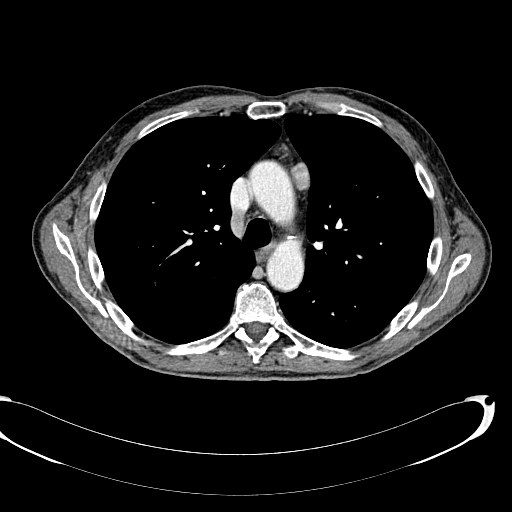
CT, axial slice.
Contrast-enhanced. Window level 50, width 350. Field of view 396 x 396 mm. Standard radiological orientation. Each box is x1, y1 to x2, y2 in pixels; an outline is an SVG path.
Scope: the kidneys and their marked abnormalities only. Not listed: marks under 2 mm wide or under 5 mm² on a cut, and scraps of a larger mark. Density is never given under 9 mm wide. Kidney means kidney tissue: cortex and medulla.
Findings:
This slice is roughly 16 cm above the level of the kidney and shows no kidney.